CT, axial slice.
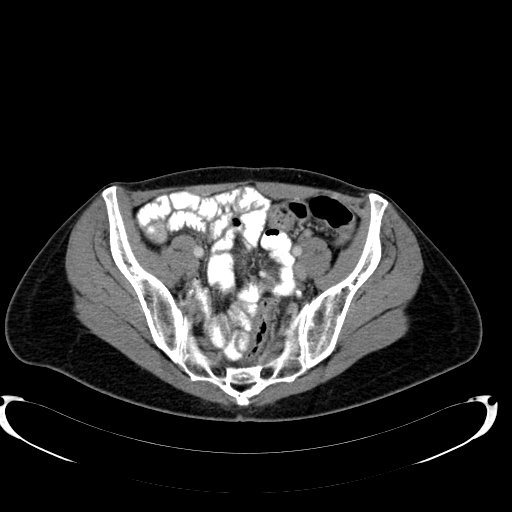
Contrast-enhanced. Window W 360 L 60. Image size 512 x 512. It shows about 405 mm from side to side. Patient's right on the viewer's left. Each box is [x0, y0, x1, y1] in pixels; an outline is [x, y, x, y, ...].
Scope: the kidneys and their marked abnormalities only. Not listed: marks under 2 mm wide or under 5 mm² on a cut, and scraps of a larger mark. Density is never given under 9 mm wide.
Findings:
This slice is roughly 10 cm below the level of the kidney and shows no kidney.